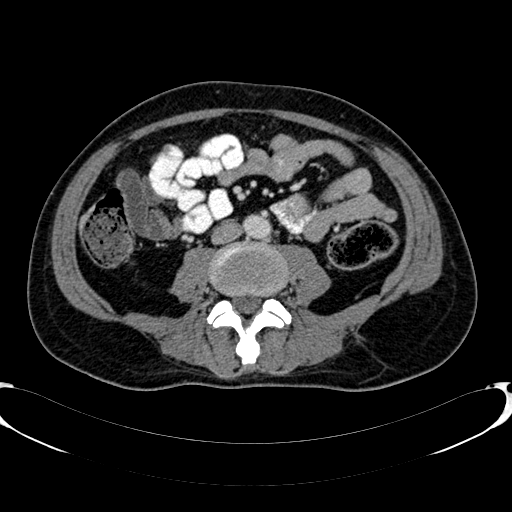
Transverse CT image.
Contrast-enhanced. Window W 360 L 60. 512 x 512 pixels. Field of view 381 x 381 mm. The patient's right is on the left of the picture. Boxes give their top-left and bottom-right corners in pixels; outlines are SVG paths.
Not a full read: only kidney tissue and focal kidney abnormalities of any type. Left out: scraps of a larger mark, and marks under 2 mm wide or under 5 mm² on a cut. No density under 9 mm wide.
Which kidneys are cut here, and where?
This slice is less than 3 cm below the level of the kidneys and shows no kidney.
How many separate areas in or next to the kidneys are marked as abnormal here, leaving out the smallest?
None.